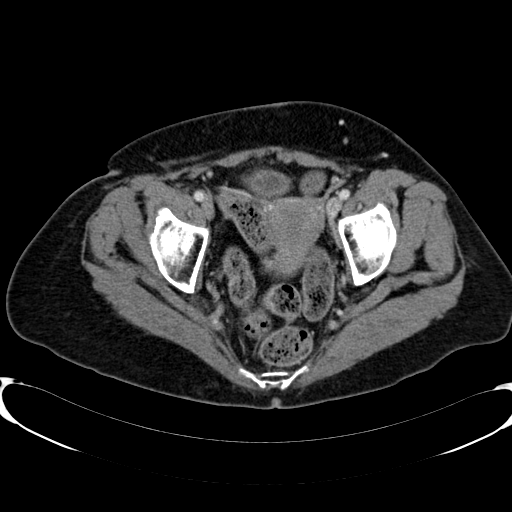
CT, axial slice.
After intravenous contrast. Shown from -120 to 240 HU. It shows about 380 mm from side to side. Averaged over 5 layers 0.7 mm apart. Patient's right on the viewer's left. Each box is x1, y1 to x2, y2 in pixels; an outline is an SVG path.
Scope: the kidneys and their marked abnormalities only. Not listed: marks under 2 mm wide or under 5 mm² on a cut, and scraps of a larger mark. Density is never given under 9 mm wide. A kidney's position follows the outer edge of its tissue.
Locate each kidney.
The slice lies below the level of the kidneys, by about 13 cm; no kidney tissue is cut.
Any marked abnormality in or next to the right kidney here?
No.
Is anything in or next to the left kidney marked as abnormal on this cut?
No.